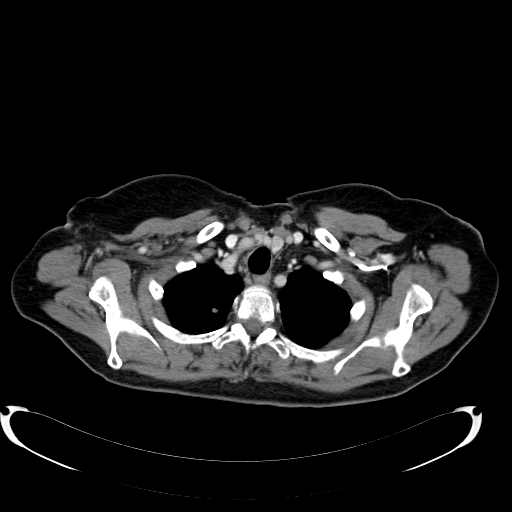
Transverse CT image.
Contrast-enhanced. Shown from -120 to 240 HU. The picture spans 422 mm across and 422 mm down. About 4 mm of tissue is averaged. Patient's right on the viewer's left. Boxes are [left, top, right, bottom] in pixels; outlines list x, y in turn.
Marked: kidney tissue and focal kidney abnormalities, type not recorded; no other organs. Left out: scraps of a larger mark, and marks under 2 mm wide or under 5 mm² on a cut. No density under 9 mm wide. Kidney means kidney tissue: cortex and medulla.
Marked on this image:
This slice is about 21 cm above the level of the kidneys and shows no kidney.